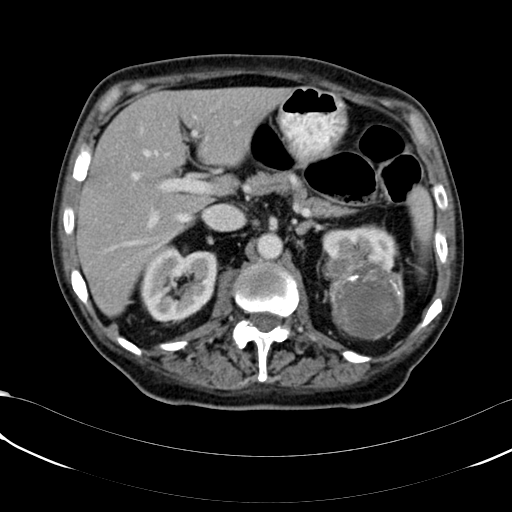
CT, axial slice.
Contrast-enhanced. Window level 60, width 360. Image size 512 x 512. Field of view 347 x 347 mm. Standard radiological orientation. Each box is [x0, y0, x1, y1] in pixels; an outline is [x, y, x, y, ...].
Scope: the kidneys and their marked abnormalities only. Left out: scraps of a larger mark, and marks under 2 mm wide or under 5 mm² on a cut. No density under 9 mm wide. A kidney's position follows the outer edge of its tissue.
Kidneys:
Right kidney tissue: outline [165, 249, 176, 249, 182, 257, 186, 257, 187, 255, 192, 254, 193, 252, 210, 252, 214, 255, 217, 261, 217, 277, 215, 278, 214, 292, 212, 293, 210, 300, 206, 302, 198, 311, 181, 320, 169, 320, 168, 322, 159, 322, 149, 313, 148, 309, 146, 308, 145, 301, 143, 300, 143, 280, 145, 279, 146, 271, 148, 270, 149, 264, 152, 262, 153, 258, 156, 255, 160, 254, 161, 252, 163, 252]. Left kidney tissue: outline [365, 227, 379, 228, 383, 230, 392, 239, 394, 254, 392, 258, 391, 267, 390, 265, 388, 271, 385, 269, 382, 269, 380, 265, 376, 262, 374, 264, 364, 263, 357, 260, 349, 254, 338, 256, 328, 260, 328, 255, 324, 241, 328, 234, 338, 231, 362, 229].
- The left kidney has an abnormality of 6.4 x 5.4 cm, outline [348, 254, 365, 263, 373, 264, 375, 262, 380, 264, 383, 269, 386, 269, 388, 271, 394, 271, 401, 276, 404, 291, 404, 312, 400, 321, 394, 329, 388, 334, 378, 339, 365, 339, 357, 337, 346, 332, 335, 323, 331, 309, 330, 295, 332, 282, 325, 278, 324, 266, 329, 260, 337, 256]; mean about 50 HU, hypodense to the adjacent parenchyma (100 HU).
The right kidney shows no marked abnormality here.